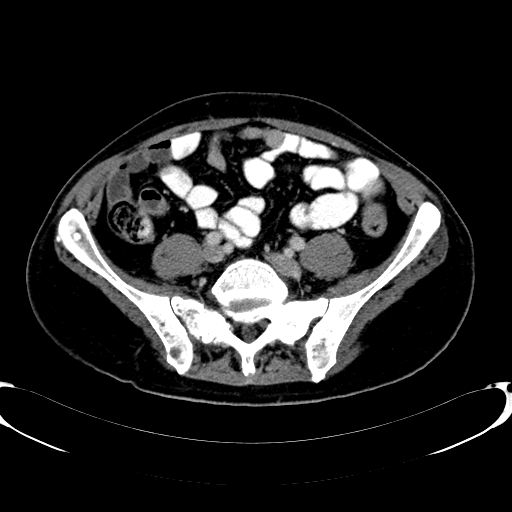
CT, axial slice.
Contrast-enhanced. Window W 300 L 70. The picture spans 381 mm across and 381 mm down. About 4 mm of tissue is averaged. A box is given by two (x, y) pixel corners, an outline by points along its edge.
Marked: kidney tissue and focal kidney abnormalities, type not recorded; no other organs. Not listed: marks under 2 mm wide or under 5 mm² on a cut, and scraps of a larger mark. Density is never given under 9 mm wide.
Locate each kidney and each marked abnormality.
No kidney is on this slice, which lies roughly 8 cm below the level of the kidneys.